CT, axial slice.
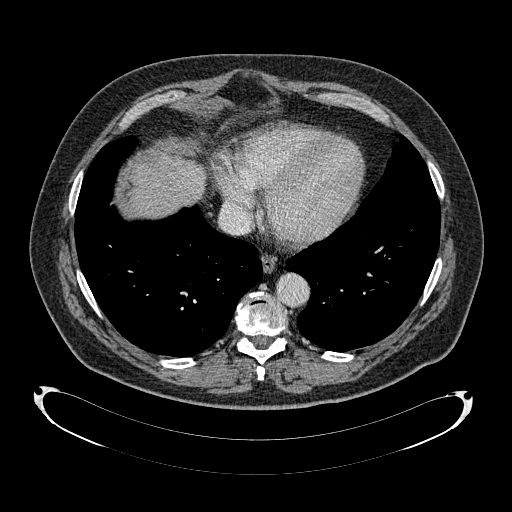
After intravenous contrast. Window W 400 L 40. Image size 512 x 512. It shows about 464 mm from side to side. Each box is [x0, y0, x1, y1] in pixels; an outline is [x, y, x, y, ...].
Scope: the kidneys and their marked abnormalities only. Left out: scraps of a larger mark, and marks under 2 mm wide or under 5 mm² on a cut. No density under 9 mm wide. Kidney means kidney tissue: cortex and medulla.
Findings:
This slice is roughly 8 cm above the level of the kidneys and shows no kidney.